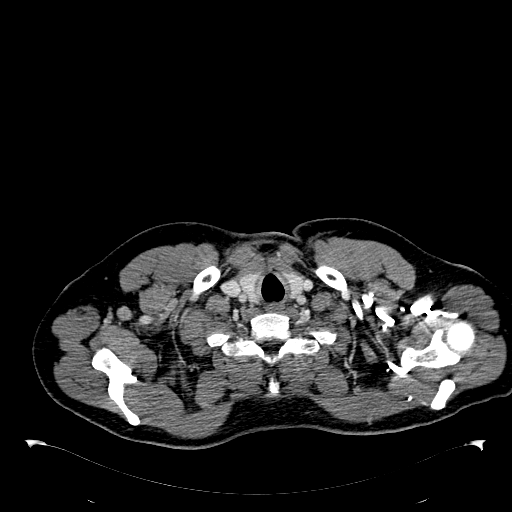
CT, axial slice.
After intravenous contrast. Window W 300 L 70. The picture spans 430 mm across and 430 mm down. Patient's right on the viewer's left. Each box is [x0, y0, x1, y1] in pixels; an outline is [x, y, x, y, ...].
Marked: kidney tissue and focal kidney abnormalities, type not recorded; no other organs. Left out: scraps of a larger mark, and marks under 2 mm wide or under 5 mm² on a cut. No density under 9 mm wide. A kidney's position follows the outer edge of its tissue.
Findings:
This slice is about 27 cm above the level of the kidneys and shows no kidney.